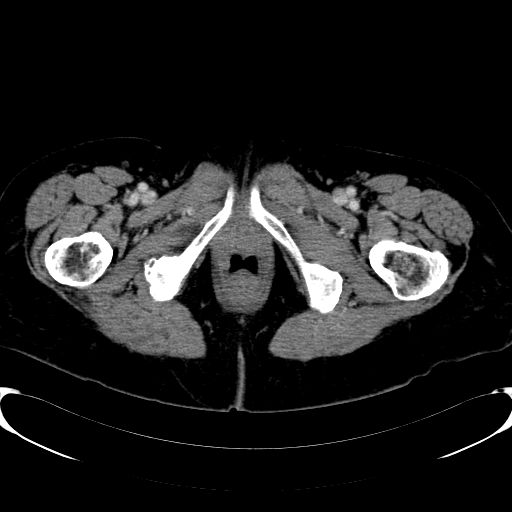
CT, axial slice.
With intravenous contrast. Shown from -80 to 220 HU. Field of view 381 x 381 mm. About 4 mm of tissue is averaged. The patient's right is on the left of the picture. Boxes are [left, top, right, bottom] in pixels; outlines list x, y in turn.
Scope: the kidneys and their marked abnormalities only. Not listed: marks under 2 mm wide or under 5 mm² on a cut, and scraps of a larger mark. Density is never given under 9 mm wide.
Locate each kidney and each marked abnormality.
This slice is roughly 18 cm below the level of the kidneys and shows no kidney.